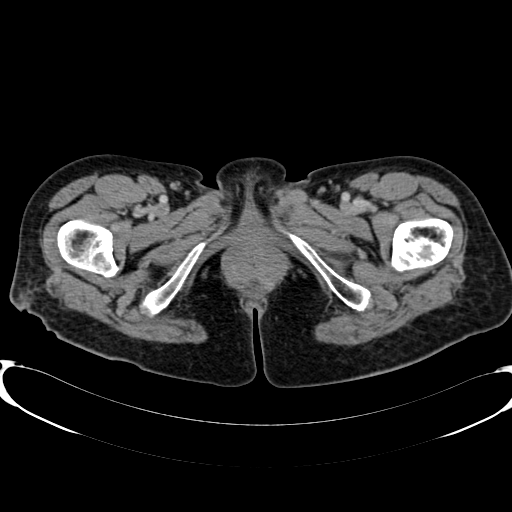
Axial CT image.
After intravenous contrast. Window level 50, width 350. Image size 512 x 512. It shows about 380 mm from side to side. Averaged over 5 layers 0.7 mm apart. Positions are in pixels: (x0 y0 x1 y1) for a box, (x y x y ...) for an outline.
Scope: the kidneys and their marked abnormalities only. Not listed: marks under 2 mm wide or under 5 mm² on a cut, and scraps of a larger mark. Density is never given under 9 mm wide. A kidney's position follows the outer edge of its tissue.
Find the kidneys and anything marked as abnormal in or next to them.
The slice lies below the level of the kidneys, by roughly 21 cm; no kidney tissue is cut.